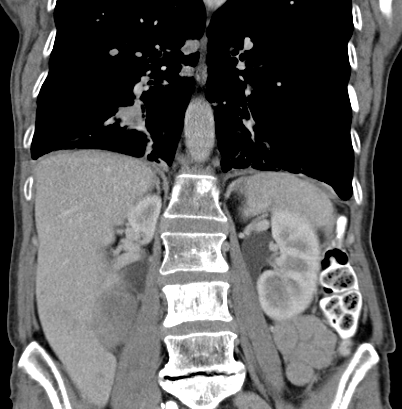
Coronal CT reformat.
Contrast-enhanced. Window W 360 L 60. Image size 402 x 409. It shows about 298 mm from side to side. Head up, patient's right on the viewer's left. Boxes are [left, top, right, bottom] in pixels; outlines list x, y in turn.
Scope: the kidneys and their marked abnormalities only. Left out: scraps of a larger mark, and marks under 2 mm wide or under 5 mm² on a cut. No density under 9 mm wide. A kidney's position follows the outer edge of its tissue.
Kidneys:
The right renal parenchyma is at [120, 193, 164, 242]. Left kidney tissue: in two parts, outline [247, 205, 255, 205, 258, 207, 261, 207, 262, 212, 259, 216, 245, 218, 243, 216, 243, 208] and outline [273, 213, 294, 214, 302, 221, 307, 223, 318, 238, 319, 247, 322, 252, 322, 256, 319, 259, 321, 275, 318, 280, 318, 286, 315, 296, 310, 305, 302, 314, 290, 320, 279, 322, 272, 320, 265, 314, 260, 301, 260, 294, 258, 289, 258, 281, 261, 275, 276, 264, 280, 258, 280, 249, 273, 239, 271, 231, 271, 215].
No focal abnormality is recorded in either kidney on this cut.